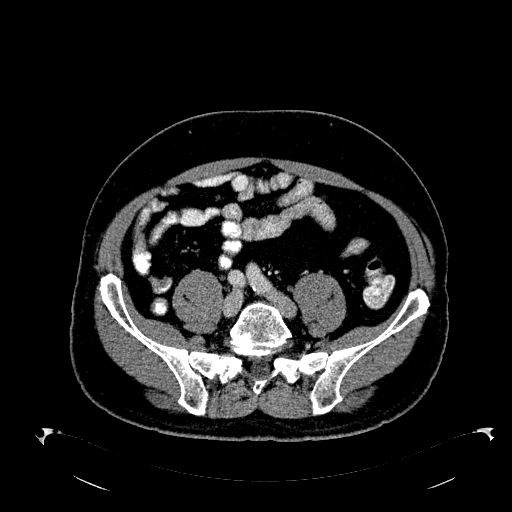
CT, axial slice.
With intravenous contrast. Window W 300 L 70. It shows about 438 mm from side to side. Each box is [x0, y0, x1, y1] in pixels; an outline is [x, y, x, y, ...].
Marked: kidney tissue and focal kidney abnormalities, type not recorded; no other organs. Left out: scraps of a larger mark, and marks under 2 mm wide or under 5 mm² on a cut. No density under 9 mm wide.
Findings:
No kidney is on this slice, which lies roughly 5 cm below the level of the kidneys.